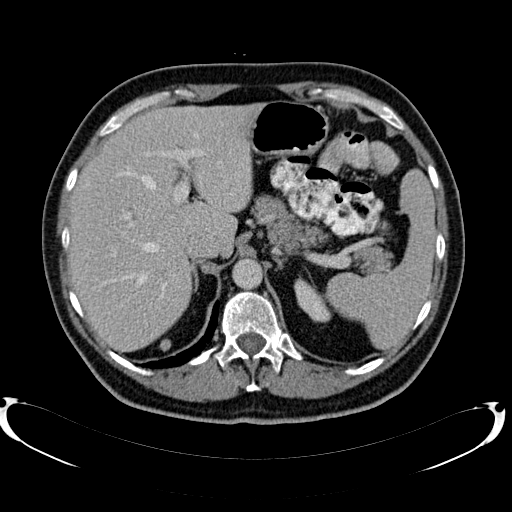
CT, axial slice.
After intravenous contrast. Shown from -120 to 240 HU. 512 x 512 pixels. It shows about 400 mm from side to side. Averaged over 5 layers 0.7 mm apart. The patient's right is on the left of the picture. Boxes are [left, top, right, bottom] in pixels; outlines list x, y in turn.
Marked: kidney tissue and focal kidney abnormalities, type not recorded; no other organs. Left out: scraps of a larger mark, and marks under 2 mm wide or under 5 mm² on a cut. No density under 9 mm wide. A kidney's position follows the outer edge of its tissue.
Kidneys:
The right kidney is not seen on this cut. The left renal parenchyma is at [293, 279, 332, 323], cut through its upper pole.
No focal abnormality is marked in the left kidney on this image.